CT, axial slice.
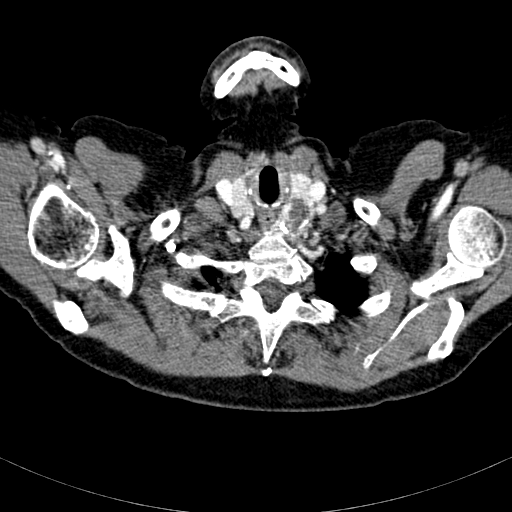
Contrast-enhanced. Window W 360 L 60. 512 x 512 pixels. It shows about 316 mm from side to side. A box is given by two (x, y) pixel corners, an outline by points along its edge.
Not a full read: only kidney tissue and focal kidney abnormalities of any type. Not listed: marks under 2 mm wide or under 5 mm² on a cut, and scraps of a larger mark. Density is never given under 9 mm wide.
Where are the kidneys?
This slice is about 19 cm above the level of the kidneys and shows no kidney.
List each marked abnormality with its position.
None.